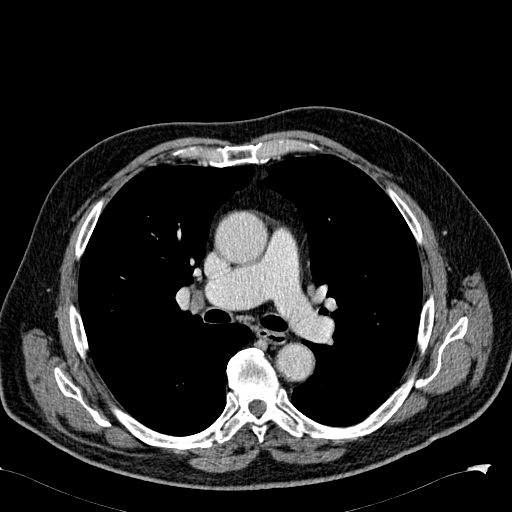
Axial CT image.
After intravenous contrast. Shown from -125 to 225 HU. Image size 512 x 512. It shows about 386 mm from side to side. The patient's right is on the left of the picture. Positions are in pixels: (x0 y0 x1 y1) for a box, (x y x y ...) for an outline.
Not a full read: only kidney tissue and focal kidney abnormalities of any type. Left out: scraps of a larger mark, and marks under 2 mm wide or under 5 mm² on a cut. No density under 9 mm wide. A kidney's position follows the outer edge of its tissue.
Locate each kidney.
The slice lies above the level of the kidney, by about 19 cm; no kidney tissue is cut.
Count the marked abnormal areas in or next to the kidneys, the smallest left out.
None.